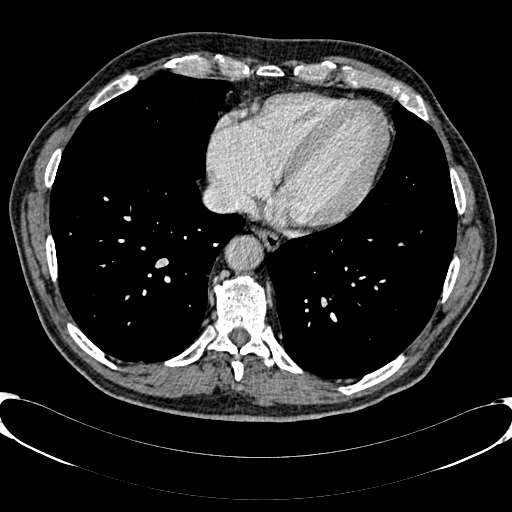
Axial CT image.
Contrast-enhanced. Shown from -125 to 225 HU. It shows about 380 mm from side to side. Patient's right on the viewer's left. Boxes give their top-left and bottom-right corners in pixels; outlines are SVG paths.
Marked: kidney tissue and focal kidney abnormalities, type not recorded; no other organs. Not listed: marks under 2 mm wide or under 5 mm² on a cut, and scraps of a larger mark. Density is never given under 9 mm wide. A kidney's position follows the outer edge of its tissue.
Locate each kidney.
No kidney is on this slice, which lies about 7 cm above the level of the kidneys.
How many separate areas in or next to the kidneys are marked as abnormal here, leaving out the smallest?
None.